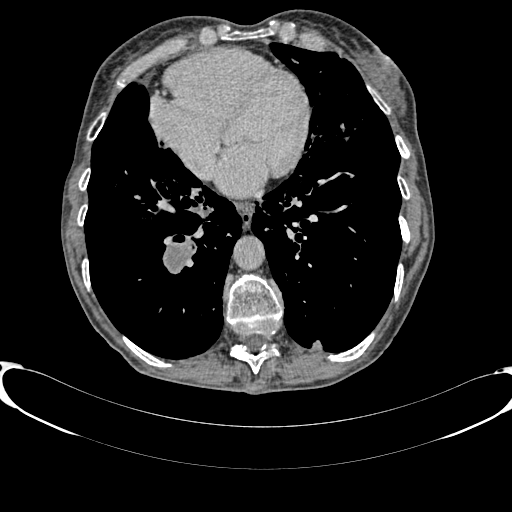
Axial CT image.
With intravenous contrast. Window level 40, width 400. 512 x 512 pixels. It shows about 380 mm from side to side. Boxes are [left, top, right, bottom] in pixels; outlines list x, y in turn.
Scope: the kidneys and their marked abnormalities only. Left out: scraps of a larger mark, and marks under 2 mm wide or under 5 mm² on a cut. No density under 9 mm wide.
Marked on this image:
The slice lies above the level of the kidneys, by about 4 cm; no kidney tissue is cut.